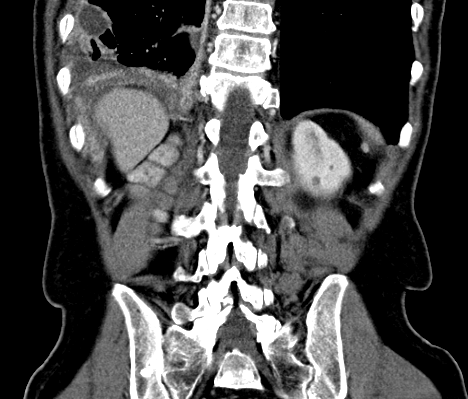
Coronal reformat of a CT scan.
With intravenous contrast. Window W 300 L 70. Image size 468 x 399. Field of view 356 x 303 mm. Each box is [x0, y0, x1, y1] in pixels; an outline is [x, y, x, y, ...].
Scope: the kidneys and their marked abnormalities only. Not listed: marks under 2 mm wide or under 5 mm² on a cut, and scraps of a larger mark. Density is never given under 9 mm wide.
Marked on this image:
No right kidney on this image. The left renal parenchyma is at [290, 117, 353, 200].
Abnormality of the left kidney, 0.5 x 0.3 cm, at [312, 178, 321, 183].